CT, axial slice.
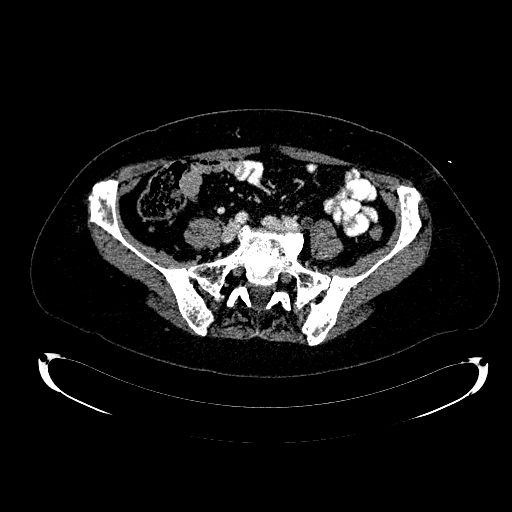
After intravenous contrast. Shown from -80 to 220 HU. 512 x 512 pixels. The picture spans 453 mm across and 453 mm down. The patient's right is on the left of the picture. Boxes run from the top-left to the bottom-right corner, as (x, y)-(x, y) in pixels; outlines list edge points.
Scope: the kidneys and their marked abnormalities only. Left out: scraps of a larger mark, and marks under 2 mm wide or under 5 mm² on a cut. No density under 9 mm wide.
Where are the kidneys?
The slice lies below the level of the kidneys, by about 4 cm; no kidney tissue is cut.
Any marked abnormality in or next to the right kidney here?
No.
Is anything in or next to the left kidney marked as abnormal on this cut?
No.